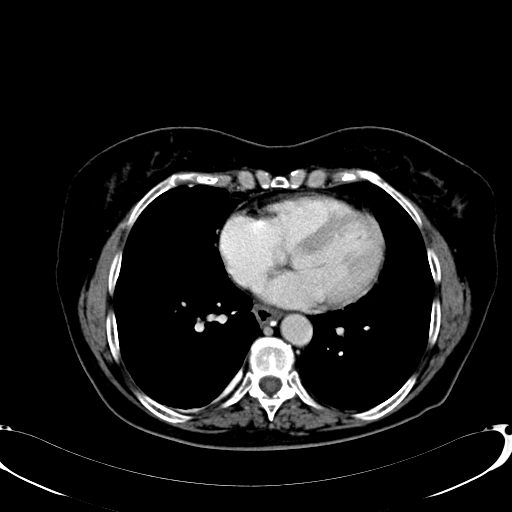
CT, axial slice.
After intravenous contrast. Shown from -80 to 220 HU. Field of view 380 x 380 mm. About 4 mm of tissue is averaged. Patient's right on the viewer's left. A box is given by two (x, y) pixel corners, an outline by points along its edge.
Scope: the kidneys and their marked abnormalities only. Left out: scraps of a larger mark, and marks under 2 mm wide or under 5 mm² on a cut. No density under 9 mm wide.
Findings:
This slice is about 9 cm above the level of the kidneys and shows no kidney.